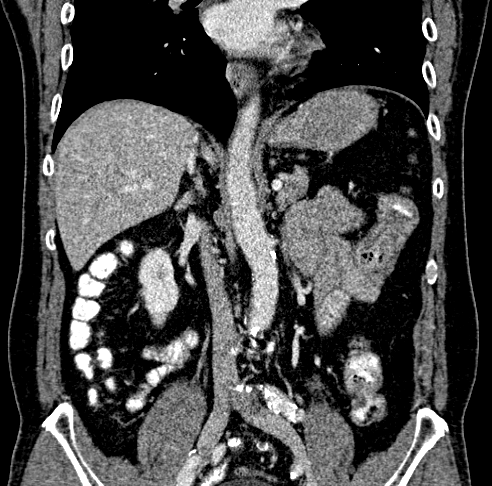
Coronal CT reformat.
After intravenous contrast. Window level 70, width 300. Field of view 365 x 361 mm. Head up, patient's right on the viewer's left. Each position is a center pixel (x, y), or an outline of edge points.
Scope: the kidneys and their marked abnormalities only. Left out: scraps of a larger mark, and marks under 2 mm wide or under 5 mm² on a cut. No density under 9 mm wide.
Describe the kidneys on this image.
Right kidney tissue: outline (156, 250) (161, 250) (167, 253) (170, 257) (171, 264) (173, 266) (174, 281) (177, 285) (178, 291) (174, 307) (166, 313) (164, 321) (159, 324) (152, 321) (147, 311) (144, 293) (144, 290) (147, 288) (143, 286) (140, 278) (140, 272) (143, 270) (143, 263) (145, 259) (149, 254). No left kidney on this image.
No focal abnormality is recorded in the right kidney on this cut.